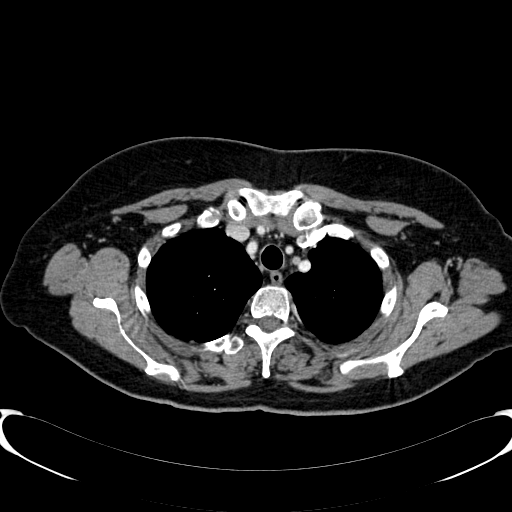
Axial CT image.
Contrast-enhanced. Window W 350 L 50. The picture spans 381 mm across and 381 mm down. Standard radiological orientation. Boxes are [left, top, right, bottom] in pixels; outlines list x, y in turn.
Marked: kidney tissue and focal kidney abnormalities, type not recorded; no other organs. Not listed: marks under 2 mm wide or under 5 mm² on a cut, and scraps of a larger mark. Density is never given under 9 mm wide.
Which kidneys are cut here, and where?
No kidney is on this slice, which lies about 25 cm above the level of the kidneys.
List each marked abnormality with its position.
None.